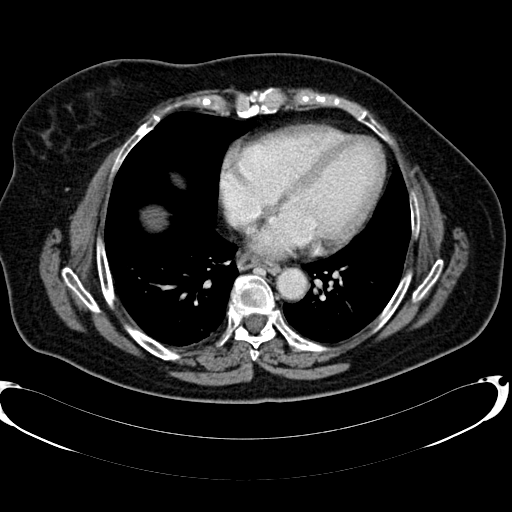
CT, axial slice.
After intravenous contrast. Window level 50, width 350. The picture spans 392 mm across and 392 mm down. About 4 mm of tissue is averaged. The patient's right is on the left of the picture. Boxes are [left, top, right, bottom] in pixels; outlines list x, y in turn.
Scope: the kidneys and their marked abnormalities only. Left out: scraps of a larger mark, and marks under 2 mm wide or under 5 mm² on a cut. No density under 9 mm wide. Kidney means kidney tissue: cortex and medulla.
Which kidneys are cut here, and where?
The slice lies above the level of the kidneys, by roughly 9 cm; no kidney tissue is cut.
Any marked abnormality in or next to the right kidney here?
No.
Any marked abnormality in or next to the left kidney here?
No.